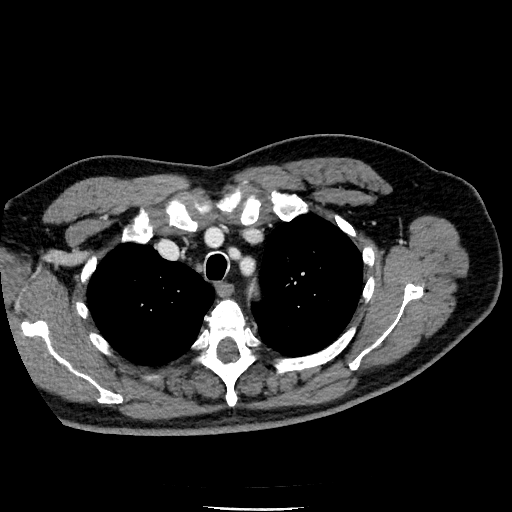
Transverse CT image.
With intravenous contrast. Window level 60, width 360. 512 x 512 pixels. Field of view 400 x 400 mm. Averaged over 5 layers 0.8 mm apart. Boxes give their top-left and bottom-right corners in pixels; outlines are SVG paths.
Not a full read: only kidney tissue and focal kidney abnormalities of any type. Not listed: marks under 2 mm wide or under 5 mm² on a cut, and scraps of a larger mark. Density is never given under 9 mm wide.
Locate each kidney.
The slice lies above the level of the kidney, by roughly 19 cm; no kidney tissue is cut.
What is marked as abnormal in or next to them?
None.